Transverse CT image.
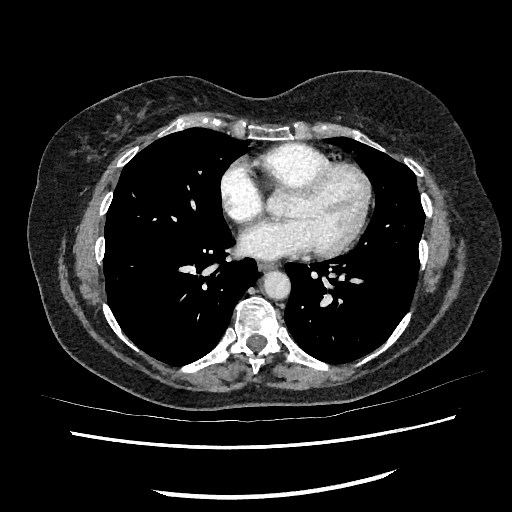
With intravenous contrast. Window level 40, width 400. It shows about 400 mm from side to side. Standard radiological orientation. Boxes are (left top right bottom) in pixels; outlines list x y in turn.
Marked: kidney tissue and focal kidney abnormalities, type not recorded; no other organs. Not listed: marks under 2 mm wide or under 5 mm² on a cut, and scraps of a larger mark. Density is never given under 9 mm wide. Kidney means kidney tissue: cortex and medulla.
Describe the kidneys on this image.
The slice lies above the level of the kidneys, by about 8 cm; no kidney tissue is cut.